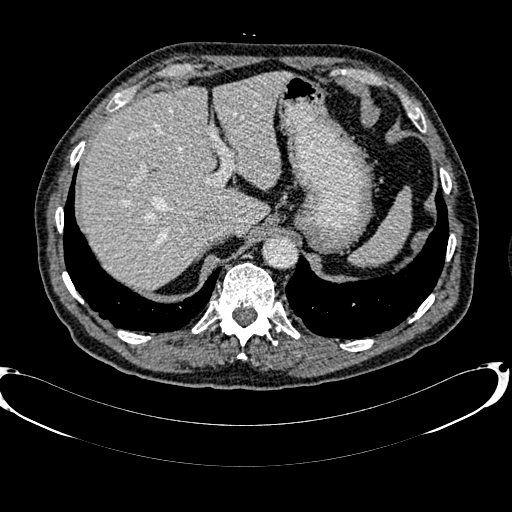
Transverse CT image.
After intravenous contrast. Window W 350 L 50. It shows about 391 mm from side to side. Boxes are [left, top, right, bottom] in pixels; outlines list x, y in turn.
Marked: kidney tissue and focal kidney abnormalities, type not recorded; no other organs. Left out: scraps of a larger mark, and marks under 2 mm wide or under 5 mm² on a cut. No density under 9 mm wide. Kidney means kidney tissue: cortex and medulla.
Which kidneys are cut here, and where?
No kidney is on this slice, which lies less than 3 cm above the level of the kidneys.
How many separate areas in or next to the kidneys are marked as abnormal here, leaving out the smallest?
None.